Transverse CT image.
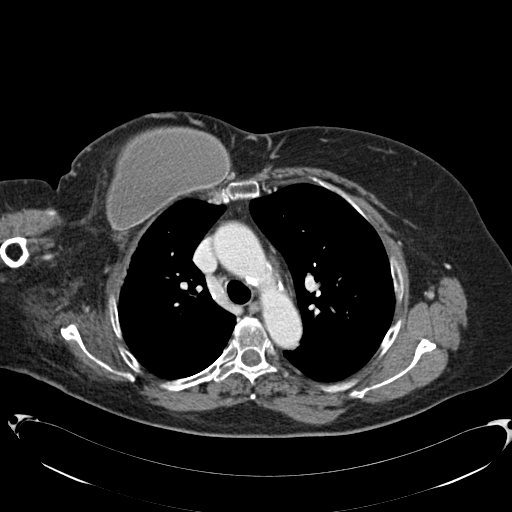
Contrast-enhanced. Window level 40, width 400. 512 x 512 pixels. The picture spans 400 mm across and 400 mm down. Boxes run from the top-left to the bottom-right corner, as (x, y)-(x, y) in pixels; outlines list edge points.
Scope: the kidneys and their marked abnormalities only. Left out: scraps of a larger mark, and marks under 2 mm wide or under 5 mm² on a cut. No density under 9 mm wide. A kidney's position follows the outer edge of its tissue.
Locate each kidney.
This slice is about 18 cm above the level of the kidneys and shows no kidney.
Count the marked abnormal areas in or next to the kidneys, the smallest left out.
None.